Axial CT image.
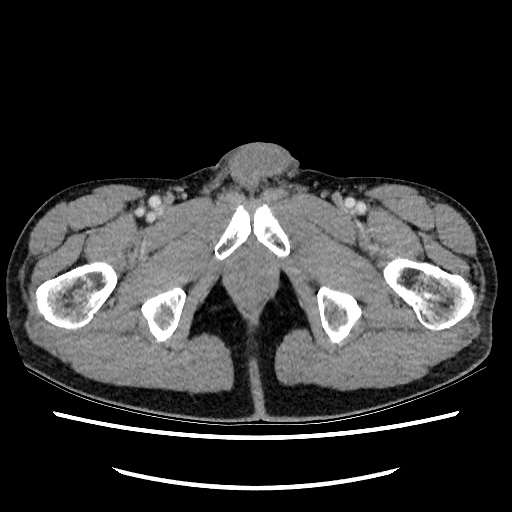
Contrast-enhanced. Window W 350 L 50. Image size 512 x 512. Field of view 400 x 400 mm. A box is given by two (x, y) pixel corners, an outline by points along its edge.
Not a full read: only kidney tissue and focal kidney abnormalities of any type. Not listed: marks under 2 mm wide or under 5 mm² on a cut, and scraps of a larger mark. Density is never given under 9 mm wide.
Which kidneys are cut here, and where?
This slice is about 23 cm below the level of the kidneys and shows no kidney.
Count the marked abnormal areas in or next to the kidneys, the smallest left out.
None.